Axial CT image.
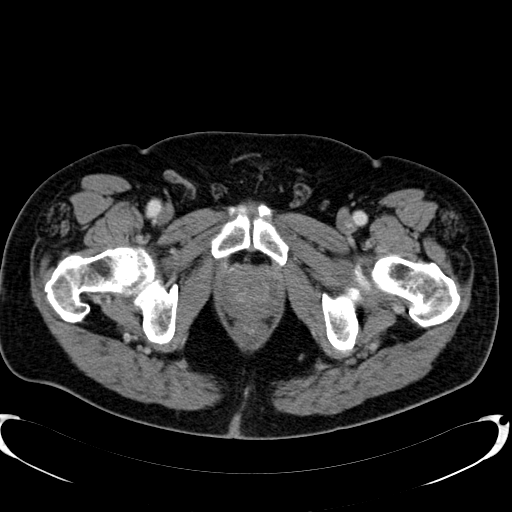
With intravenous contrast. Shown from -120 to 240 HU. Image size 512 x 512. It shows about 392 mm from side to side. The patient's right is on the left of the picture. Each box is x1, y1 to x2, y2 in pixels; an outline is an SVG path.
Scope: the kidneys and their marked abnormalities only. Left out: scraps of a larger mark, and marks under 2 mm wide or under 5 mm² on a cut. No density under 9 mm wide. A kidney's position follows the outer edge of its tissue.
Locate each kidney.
No kidney is on this slice, which lies about 17 cm below the level of the kidneys.
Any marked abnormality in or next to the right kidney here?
No.
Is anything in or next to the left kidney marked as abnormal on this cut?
No.